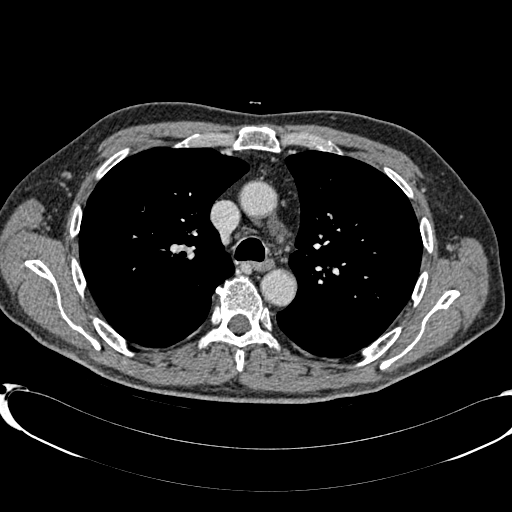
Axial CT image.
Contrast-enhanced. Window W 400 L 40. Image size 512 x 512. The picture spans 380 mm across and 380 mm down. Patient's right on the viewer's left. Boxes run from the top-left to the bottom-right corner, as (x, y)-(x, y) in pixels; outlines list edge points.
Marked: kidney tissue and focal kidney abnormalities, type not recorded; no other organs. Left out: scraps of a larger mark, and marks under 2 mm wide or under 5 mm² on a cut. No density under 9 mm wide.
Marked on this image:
No kidney is on this slice, which lies about 22 cm above the level of the kidney.